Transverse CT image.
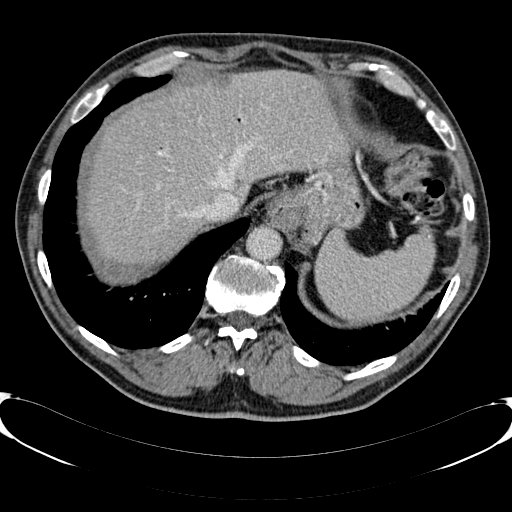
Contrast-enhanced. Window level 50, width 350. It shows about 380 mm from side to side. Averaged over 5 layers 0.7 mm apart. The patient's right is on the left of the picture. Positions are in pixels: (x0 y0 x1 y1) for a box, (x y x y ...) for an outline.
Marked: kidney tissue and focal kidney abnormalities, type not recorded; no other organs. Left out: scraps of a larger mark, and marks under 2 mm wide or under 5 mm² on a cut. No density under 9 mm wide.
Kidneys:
This slice is about 3 cm above the level of the kidneys and shows no kidney.